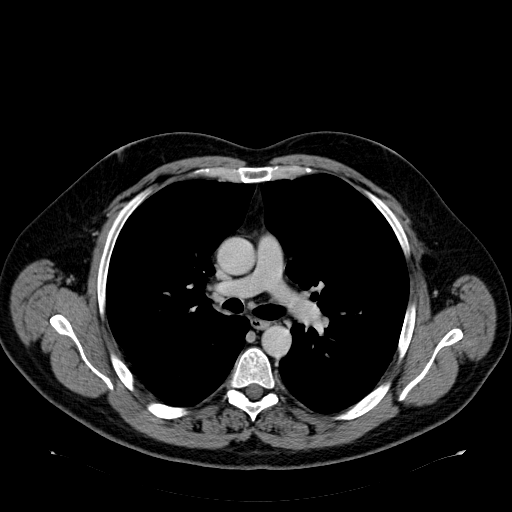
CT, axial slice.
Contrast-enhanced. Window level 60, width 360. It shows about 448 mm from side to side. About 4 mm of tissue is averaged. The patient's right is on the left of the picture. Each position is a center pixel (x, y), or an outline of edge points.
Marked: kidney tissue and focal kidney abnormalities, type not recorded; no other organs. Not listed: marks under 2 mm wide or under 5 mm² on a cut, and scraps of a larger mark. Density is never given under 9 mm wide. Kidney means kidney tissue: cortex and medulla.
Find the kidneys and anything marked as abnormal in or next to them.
No kidney is on this slice, which lies roughly 17 cm above the level of the kidneys.